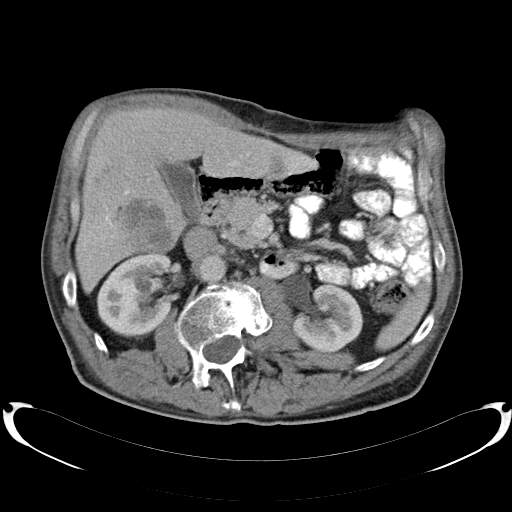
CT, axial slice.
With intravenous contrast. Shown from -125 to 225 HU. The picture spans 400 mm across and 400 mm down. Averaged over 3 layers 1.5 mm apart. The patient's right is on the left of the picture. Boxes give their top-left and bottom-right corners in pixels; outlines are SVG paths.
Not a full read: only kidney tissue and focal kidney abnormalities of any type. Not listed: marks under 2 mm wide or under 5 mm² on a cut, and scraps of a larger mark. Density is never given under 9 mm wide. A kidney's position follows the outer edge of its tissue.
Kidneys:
Right kidney tissue: x1=95 y1=253 x2=174 y2=337; the slice crosses its interpolar region. The left renal parenchyma is at x1=292 y1=282 x2=365 y2=354.
No focal abnormality is recorded in either kidney on this cut.